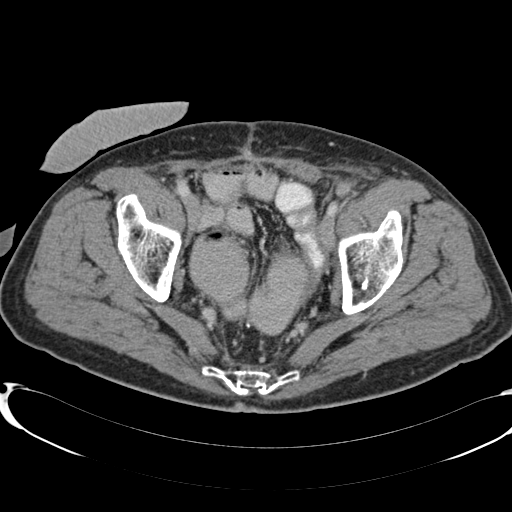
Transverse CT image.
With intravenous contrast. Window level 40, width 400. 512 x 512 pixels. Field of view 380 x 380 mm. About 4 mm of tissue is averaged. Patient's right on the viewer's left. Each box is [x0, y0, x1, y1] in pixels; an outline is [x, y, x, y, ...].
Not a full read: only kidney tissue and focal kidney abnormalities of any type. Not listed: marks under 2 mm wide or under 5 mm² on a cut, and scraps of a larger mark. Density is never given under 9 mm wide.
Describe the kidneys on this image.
The slice lies below the level of the kidney, by roughly 11 cm; no kidney tissue is cut.